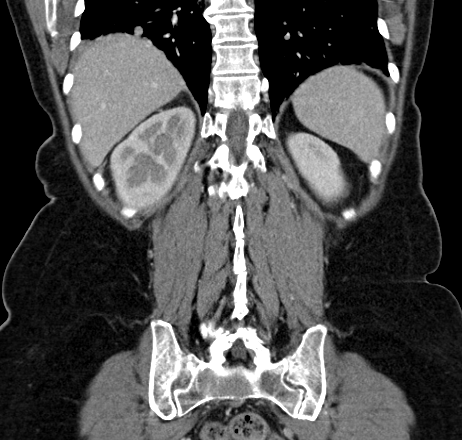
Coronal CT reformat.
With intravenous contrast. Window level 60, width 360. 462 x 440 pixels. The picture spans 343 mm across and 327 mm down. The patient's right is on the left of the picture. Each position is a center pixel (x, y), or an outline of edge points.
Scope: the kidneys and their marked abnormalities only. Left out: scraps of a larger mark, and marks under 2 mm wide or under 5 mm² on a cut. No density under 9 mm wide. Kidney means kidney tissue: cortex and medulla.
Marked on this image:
Right kidney tissue: outline (182, 106) (192, 111) (195, 120) (191, 135) (191, 145) (189, 152) (177, 173) (170, 191) (161, 204) (151, 208) (148, 211) (141, 211) (136, 209) (123, 202) (117, 194) (111, 164) (114, 151) (119, 144) (125, 140) (135, 129) (154, 114) (161, 110) (171, 107). Left kidney tissue: outline (297, 133) (309, 133) (316, 136) (335, 151) (339, 158) (341, 170) (345, 178) (346, 184) (345, 192) (339, 199) (327, 202) (320, 198) (299, 171) (288, 147) (288, 141) (290, 137) (293, 134).
No focal abnormality is marked in the left kidney on this image.